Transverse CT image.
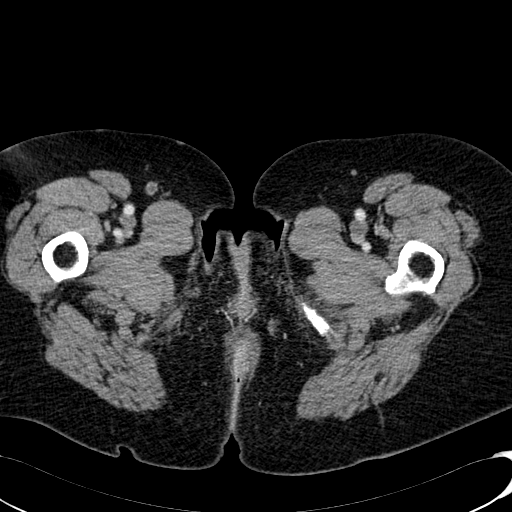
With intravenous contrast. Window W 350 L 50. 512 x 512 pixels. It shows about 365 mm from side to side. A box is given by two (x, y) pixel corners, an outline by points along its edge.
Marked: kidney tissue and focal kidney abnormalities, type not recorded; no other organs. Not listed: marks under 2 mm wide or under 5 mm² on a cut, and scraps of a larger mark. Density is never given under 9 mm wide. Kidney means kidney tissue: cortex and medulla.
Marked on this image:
No kidney is on this slice, which lies roughly 21 cm below the level of the kidneys.